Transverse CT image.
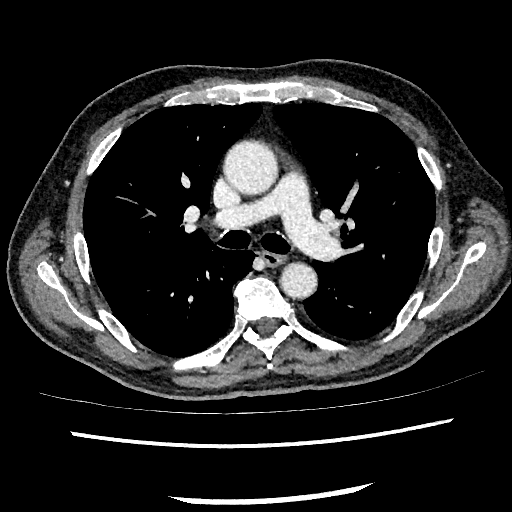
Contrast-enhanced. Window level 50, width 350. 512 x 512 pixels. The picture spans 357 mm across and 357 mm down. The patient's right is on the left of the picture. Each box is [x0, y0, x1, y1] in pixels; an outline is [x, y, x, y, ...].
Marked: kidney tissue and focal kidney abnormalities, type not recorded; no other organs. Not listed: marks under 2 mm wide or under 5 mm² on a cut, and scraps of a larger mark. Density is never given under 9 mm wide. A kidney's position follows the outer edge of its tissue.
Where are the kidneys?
This slice is roughly 15 cm above the level of the kidneys and shows no kidney.
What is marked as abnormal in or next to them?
None.